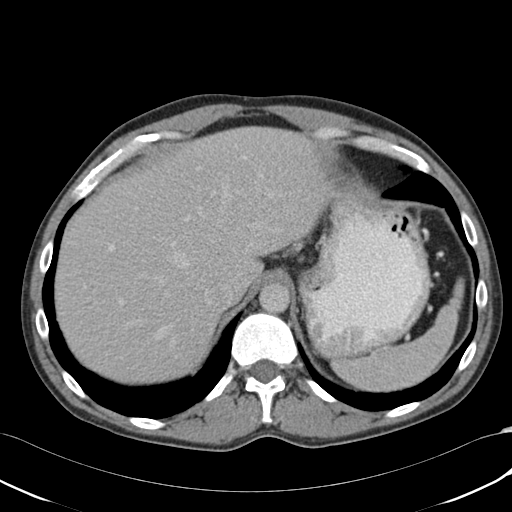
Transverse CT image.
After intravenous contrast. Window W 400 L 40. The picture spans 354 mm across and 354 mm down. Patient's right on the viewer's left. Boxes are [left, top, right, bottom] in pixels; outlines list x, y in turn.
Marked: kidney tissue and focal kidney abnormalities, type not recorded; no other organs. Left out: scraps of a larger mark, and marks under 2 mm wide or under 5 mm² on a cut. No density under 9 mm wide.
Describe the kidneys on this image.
The slice lies above the level of the kidneys, by about 3 cm; no kidney tissue is cut.